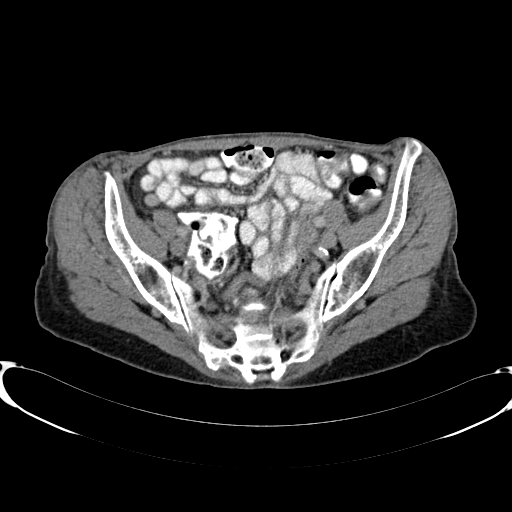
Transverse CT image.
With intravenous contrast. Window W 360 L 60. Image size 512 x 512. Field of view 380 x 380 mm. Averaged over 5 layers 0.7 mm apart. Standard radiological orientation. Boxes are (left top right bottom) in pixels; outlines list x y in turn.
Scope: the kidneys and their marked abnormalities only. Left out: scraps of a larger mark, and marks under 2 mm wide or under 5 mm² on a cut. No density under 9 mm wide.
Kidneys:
No kidney is on this slice, which lies roughly 8 cm below the level of the kidneys.